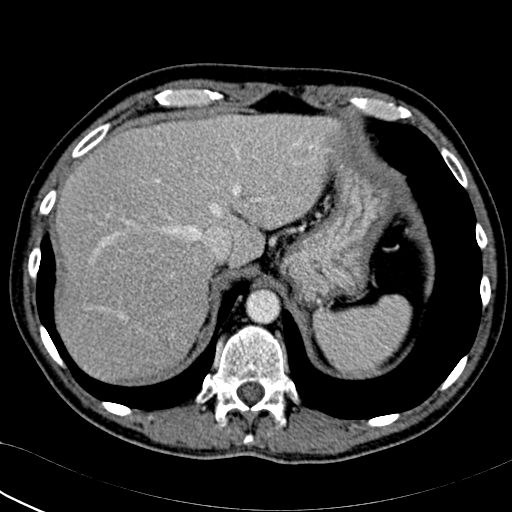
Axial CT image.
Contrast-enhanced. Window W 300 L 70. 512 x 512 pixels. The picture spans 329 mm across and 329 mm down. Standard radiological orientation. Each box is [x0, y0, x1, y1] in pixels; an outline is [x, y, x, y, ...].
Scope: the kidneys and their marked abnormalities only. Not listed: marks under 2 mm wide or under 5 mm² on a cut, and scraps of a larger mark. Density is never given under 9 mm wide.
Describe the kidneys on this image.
The slice lies above the level of the kidney, by less than 3 cm; no kidney tissue is cut.